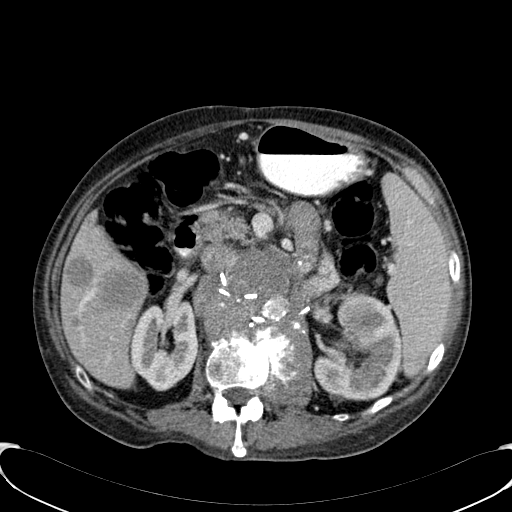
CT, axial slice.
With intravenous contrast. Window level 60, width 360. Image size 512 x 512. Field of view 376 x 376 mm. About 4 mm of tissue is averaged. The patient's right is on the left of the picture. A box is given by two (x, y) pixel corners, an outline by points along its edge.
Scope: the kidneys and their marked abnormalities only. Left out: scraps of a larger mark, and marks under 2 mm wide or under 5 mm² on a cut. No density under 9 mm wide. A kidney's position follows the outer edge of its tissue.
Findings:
The right renal parenchyma is at (130, 301)-(200, 393). Left kidney tissue: (313, 294)-(403, 401), cut through its mid portion.
No focal abnormality is marked in either kidney on this image.